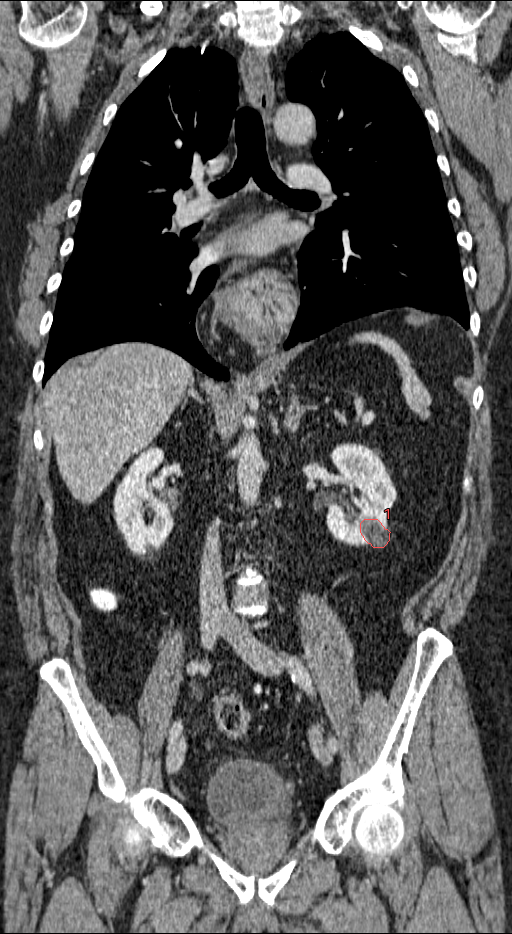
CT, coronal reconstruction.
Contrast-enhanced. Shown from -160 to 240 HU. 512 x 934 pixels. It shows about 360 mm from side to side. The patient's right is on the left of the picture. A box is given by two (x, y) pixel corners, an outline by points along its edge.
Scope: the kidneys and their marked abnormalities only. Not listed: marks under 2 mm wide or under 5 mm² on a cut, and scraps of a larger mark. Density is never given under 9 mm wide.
Right kidney tissue: (112, 446)-(175, 562). Left kidney tissue: outline (344, 444) (358, 444) (360, 446) (367, 446) (372, 450) (384, 464) (385, 470) (390, 476) (396, 491) (396, 499) (387, 517) (387, 531) (384, 531) (377, 521) (365, 521) (362, 524) (362, 532) (369, 543) (364, 546) (350, 546) (342, 542) (331, 533) (327, 526) (327, 510) (330, 504) (332, 503) (341, 506) (346, 517) (351, 520) (355, 518) (360, 513) (360, 509) (356, 502) (360, 498) (360, 490) (353, 486) (350, 486) (346, 477) (338, 471) (331, 455) (337, 446) (342, 446).
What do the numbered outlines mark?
1. Lesion of the left kidney, lateral lower pole, 22 mm, average density 15 HU, lower than the kidney tissue beside it (about 145 HU).
Marked but not outlined on the picture:
Lesion of the right kidney, at (145, 541)-(158, 554); only its edge is cut here.